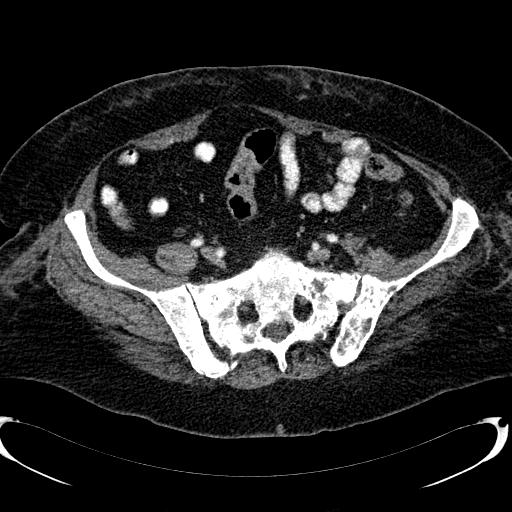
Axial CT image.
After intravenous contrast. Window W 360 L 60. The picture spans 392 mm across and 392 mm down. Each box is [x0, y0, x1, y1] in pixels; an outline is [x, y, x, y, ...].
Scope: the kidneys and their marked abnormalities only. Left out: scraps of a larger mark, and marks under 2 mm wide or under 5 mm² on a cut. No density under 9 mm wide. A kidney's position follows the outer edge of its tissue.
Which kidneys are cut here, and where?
This slice is roughly 9 cm below the level of the kidneys and shows no kidney.
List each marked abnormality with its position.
None.